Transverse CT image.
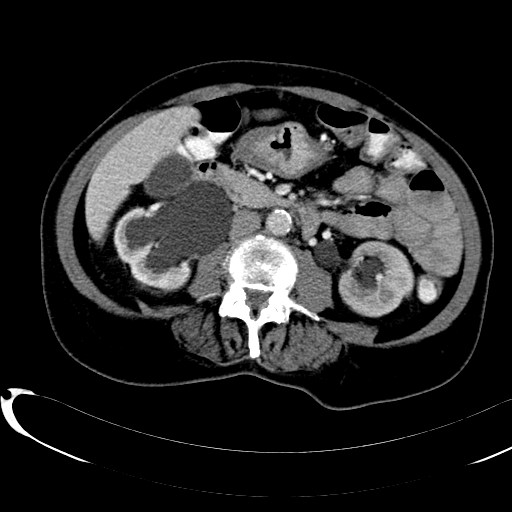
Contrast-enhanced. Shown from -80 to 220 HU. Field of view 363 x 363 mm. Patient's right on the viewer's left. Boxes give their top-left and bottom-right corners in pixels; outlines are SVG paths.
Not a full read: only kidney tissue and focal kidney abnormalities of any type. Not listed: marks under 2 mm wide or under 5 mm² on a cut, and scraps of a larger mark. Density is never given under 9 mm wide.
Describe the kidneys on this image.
The right renal parenchyma is at x1=113 y1=206 x2=192 y2=292. The left renal parenchyma is at x1=337 y1=239 x2=417 y2=319.
No focal abnormality is recorded in either kidney on this cut.